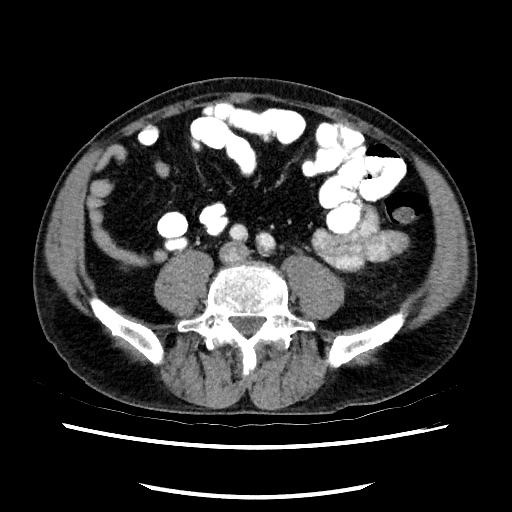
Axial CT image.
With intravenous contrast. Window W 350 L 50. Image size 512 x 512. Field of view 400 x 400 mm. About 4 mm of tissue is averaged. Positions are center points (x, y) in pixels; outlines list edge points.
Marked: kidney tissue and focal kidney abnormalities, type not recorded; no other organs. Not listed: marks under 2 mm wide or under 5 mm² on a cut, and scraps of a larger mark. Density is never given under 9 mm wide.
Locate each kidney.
The slice lies below the level of the kidneys, by roughly 4 cm; no kidney tissue is cut.
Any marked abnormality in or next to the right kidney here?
No.
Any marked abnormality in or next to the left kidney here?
No.